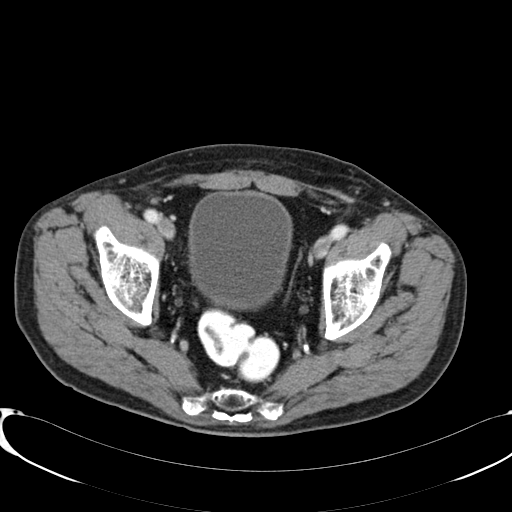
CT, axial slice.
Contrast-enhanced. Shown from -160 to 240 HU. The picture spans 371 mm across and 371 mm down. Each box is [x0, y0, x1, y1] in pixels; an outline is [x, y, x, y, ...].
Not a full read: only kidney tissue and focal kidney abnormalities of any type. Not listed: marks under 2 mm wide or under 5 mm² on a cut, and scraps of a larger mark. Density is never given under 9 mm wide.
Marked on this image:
No kidney is on this slice, which lies about 15 cm below the level of the kidneys.